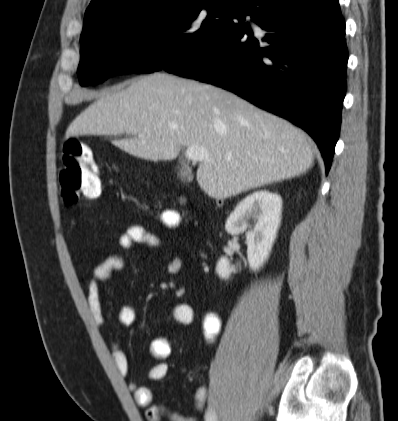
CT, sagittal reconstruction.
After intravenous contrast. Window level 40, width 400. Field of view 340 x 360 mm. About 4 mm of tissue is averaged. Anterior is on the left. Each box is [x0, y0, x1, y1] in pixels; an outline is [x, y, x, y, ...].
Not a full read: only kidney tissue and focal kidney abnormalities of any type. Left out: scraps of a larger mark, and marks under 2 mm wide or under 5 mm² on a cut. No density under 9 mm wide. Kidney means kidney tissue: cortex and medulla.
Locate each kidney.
Right kidney tissue: in two parts, outline [220, 258, 226, 258, 228, 261, 229, 275, 226, 279, 222, 279, 218, 273, 217, 263] and outline [263, 189, 278, 195, 283, 206, 280, 224, 272, 251, 260, 266, 261, 268, 255, 270, 251, 268, 248, 257, 247, 245, 247, 235, 249, 231, 253, 229, 253, 222, 250, 220, 249, 230, 236, 235, 231, 235, 228, 233, 225, 227, 231, 213, 242, 200].
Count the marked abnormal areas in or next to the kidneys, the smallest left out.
None.
No abnormality is recorded in the right kidney on this cut.